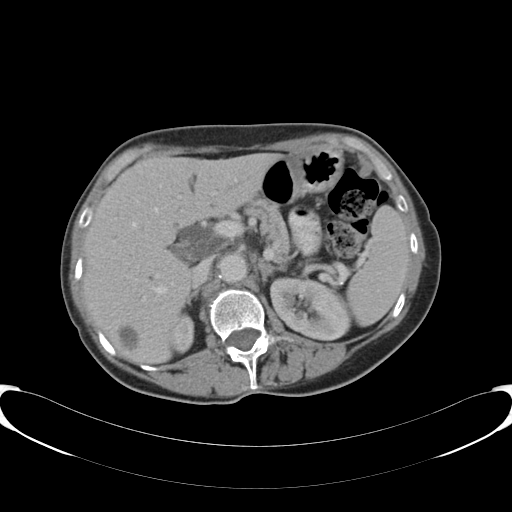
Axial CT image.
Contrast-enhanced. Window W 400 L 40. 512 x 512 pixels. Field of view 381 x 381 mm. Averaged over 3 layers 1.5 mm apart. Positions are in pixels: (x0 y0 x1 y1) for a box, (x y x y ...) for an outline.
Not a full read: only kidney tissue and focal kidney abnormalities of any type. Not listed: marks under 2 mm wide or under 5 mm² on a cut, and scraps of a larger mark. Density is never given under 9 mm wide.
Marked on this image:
Right kidney tissue: (170 313 196 356), cut through its upper pole. Left kidney tissue: (268 276 352 343), cut through its upper pole.
No focal abnormality is marked in either kidney on this image.